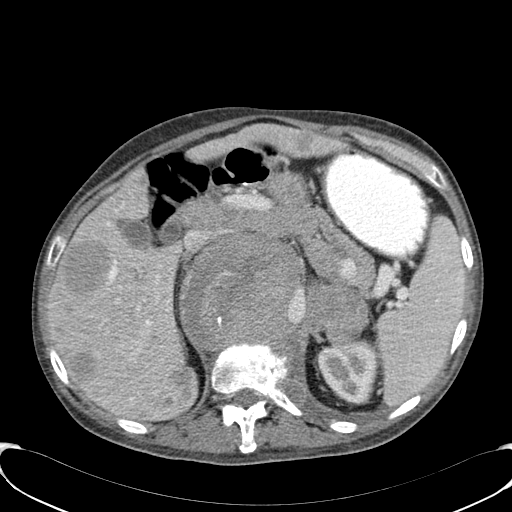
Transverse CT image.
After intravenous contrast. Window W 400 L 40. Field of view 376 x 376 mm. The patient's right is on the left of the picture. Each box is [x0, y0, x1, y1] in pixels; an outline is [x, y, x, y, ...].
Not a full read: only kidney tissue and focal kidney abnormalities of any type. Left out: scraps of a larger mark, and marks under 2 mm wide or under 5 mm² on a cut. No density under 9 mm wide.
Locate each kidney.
The right kidney is not seen on this cut. Left kidney tissue: outline [350, 343, 368, 344, 371, 348, 376, 361, 376, 375, 373, 384, 372, 394, 369, 400, 364, 403, 355, 403, 350, 401, 343, 398, 336, 392, 325, 380, 318, 363, 321, 352, 327, 348, 339, 348], at the level of its upper third.
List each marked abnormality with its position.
No focal abnormality is marked in the left kidney on this image.